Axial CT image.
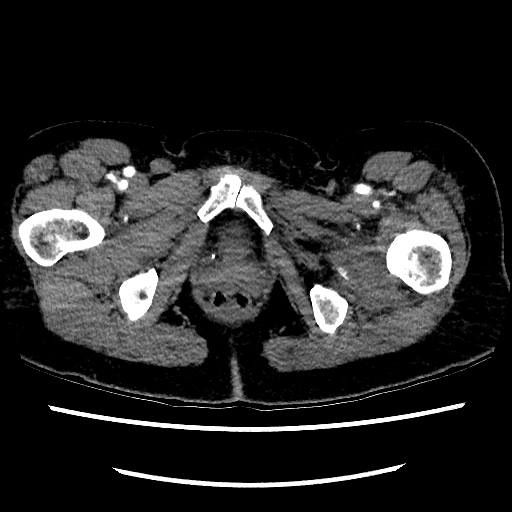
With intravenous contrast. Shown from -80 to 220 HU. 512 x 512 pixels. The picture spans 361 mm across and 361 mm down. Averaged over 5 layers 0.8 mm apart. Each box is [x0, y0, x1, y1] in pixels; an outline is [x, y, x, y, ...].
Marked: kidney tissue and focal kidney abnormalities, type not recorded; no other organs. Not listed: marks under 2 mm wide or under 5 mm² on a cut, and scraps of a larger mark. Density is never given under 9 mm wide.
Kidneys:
No kidney is on this slice, which lies roughly 17 cm below the level of the kidneys.